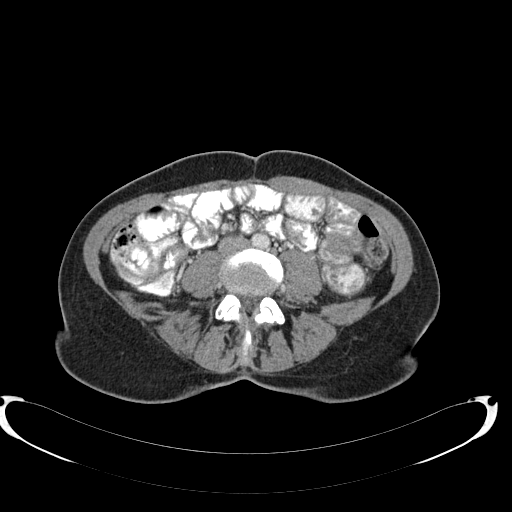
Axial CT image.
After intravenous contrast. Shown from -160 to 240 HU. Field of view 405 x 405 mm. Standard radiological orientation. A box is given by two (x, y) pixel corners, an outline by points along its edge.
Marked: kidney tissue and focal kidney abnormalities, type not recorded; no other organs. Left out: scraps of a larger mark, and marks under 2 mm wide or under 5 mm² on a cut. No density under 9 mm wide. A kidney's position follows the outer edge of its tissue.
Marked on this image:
This slice is about 3 cm below the level of the kidney and shows no kidney.